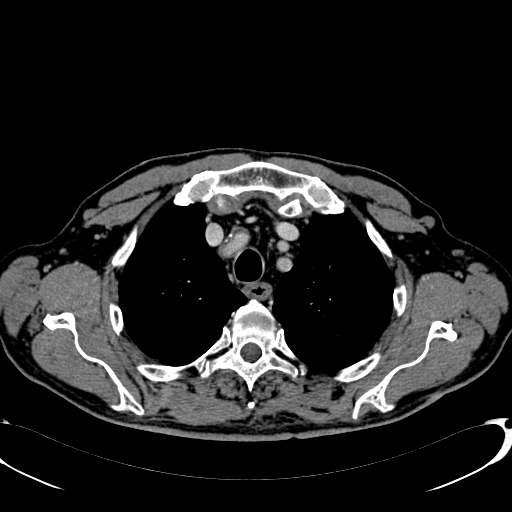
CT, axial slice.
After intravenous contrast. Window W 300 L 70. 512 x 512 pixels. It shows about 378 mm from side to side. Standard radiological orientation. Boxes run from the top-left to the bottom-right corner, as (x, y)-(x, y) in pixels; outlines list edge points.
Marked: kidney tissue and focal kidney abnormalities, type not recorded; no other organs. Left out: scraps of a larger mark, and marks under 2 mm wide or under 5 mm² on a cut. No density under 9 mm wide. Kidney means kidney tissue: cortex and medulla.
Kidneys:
No kidney is on this slice, which lies about 26 cm above the level of the kidneys.